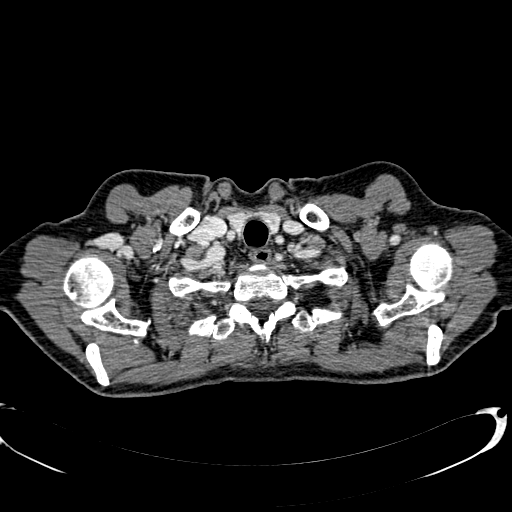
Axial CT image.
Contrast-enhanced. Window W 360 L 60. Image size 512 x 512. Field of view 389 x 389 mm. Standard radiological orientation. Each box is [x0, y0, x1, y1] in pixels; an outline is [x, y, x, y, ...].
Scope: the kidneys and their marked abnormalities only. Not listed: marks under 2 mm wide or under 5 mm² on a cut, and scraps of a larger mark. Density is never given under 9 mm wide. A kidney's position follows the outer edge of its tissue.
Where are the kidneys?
No kidney is on this slice, which lies about 27 cm above the level of the kidney.
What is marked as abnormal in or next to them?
None.